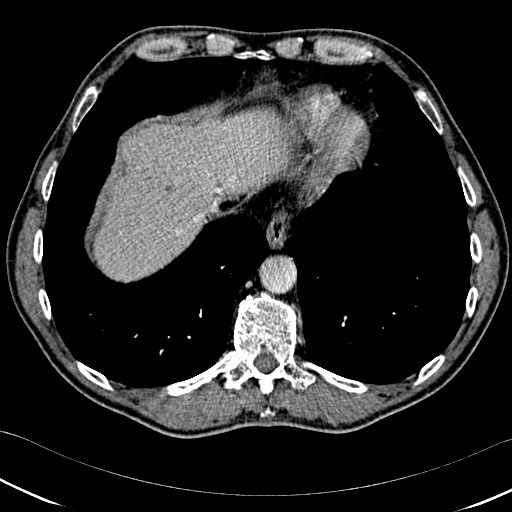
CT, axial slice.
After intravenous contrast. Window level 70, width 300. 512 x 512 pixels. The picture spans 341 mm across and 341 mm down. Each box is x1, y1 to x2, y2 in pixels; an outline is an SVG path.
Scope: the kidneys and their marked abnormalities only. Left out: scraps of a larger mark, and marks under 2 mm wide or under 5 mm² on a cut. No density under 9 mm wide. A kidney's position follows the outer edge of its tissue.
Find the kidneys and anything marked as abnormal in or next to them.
This slice is roughly 3 cm above the level of the kidneys and shows no kidney.